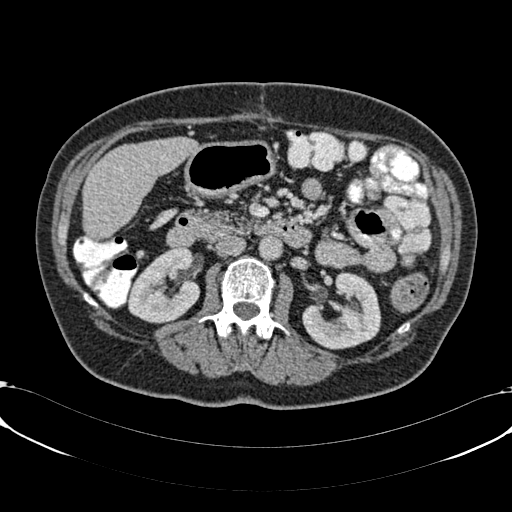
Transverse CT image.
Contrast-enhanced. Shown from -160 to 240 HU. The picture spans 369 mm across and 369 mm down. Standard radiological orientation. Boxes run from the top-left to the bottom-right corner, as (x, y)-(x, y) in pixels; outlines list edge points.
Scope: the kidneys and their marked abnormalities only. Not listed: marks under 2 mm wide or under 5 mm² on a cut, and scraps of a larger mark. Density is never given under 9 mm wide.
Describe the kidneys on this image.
Right kidney tissue: outline (174, 249) (190, 250) (192, 253) (191, 265) (187, 268) (177, 270) (167, 276) (164, 276) (162, 278) (160, 284) (164, 287) (167, 287) (165, 290) (166, 292) (168, 296) (170, 298) (179, 291) (184, 281) (197, 282) (201, 289) (199, 299) (183, 316) (173, 321) (151, 322) (144, 320) (138, 316) (134, 316) (128, 308) (128, 298) (135, 281) (151, 262) (161, 254), at the level of its mid portion. Left kidney tissue: outline (343, 273) (356, 274) (366, 280) (373, 287) (377, 295) (381, 311) (382, 323) (380, 330) (375, 337) (367, 342) (348, 349) (331, 350) (315, 342) (308, 334) (303, 325) (302, 315) (306, 308) (310, 305) (317, 306) (323, 314) (330, 320) (339, 318) (342, 315) (342, 310) (347, 310) (352, 315) (359, 314) (361, 309) (361, 305) (359, 301) (357, 299) (341, 295) (338, 290) (338, 287) (336, 287) (335, 285) (336, 277); the slice crosses its mid portion.
The right kidney shows no marked lesion here.